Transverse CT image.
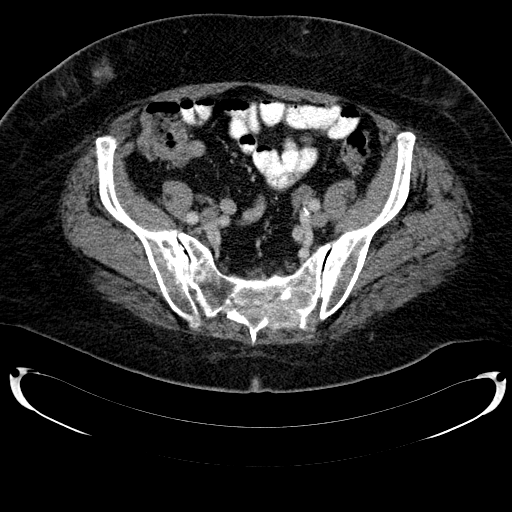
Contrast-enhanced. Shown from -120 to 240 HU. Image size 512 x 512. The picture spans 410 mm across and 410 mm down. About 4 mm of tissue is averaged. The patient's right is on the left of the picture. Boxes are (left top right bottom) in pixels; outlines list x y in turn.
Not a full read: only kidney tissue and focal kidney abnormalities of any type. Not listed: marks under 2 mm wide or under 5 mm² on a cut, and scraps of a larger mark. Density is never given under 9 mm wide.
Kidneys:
No kidney is on this slice, which lies about 7 cm below the level of the kidney.